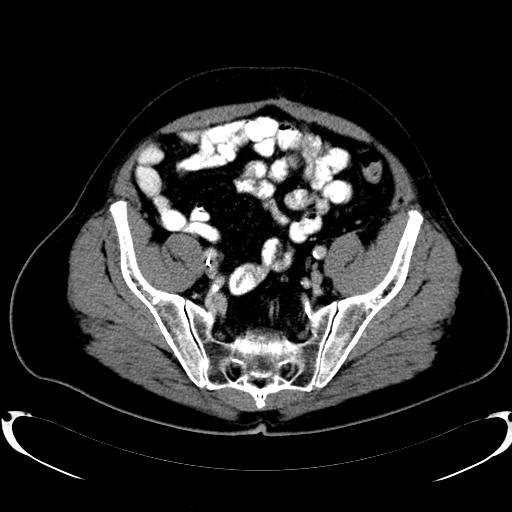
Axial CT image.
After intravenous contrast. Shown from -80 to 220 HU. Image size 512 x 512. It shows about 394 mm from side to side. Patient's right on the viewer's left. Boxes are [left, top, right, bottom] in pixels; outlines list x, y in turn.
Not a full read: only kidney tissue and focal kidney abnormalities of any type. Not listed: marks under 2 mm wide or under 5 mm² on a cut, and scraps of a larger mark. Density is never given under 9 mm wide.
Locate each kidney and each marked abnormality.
The slice lies below the level of the kidneys, by roughly 10 cm; no kidney tissue is cut.